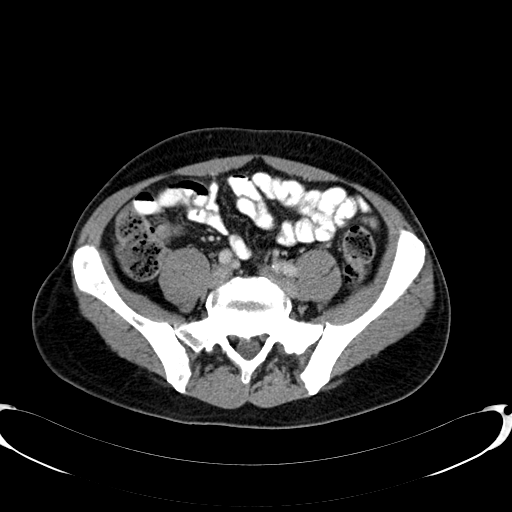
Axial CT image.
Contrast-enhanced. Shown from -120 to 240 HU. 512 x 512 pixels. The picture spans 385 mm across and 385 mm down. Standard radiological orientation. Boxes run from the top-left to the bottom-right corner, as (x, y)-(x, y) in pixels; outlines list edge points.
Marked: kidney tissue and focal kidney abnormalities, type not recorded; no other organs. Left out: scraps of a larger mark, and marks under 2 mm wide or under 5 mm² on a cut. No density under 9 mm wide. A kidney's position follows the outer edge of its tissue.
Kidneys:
No kidney is on this slice, which lies roughly 5 cm below the level of the kidneys.